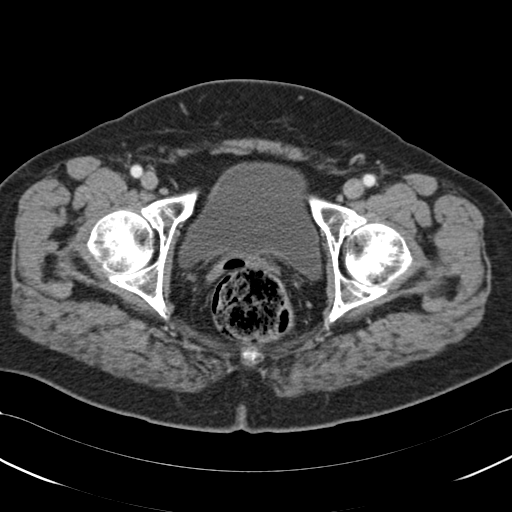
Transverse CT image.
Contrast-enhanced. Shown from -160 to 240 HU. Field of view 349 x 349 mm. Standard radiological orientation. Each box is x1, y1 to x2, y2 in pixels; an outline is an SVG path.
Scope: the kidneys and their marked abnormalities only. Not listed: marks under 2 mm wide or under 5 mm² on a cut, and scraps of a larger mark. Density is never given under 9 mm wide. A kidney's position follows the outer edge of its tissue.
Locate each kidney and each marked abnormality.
No kidney is on this slice, which lies roughly 16 cm below the level of the kidneys.